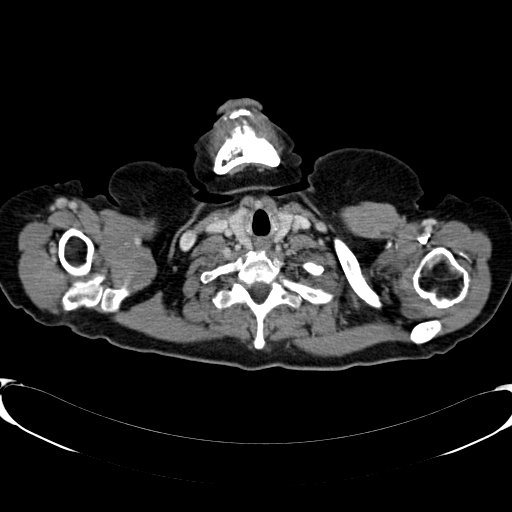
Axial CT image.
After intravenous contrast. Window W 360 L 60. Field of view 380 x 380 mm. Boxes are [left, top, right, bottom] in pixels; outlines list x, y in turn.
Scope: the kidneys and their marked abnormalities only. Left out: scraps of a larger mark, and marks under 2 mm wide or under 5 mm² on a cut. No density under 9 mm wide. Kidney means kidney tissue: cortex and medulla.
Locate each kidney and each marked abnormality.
This slice is about 20 cm above the level of the kidneys and shows no kidney.